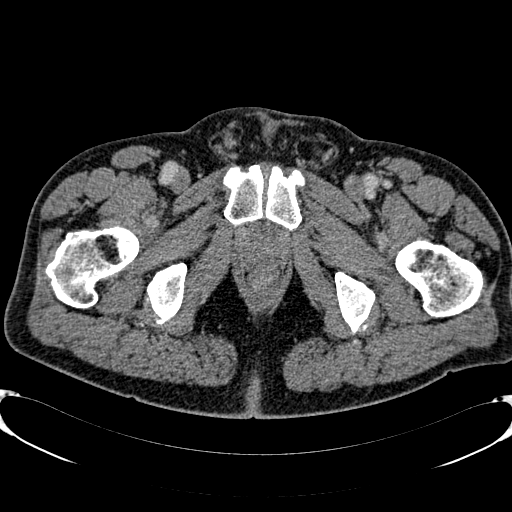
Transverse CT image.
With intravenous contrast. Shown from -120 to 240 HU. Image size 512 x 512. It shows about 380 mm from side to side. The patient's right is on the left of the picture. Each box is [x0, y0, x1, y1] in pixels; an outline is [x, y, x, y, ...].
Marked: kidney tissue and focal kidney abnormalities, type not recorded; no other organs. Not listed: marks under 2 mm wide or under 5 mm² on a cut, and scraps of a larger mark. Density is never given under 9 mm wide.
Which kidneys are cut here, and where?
The slice lies below the level of the kidneys, by roughly 20 cm; no kidney tissue is cut.
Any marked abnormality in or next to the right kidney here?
No.
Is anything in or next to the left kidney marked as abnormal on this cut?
No.